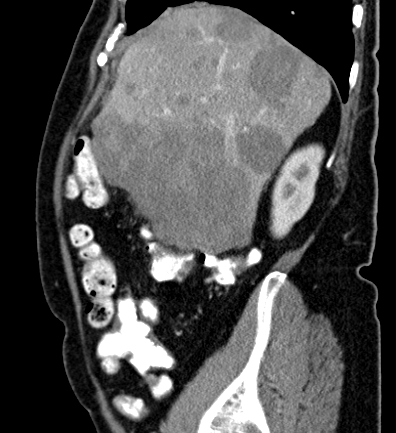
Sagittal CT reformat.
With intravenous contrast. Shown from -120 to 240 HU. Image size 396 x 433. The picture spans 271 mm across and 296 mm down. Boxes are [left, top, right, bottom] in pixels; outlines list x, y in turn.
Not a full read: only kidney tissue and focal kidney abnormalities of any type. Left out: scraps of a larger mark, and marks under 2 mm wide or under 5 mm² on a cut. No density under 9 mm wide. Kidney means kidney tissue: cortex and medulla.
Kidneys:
Right kidney tissue: [270, 142, 327, 241].
No abnormality is recorded in the right kidney on this cut.